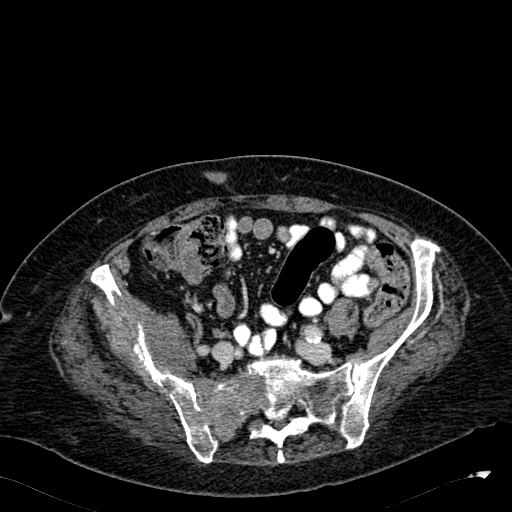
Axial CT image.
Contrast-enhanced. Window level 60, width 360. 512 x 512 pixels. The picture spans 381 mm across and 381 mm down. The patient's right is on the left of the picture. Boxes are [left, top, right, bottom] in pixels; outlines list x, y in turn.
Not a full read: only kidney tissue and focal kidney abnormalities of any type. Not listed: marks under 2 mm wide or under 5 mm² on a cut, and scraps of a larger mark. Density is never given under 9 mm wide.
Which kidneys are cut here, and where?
The slice lies below the level of the kidneys, by about 6 cm; no kidney tissue is cut.
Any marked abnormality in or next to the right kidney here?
No.
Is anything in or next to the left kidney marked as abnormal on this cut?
No.